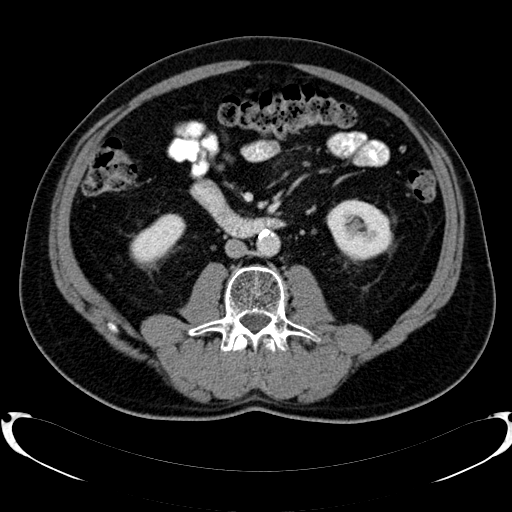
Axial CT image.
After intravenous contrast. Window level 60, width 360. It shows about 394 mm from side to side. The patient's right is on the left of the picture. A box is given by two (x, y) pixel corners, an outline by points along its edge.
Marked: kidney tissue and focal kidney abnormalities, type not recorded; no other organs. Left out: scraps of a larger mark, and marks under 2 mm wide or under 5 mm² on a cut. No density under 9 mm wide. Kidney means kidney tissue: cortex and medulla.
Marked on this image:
Right kidney tissue: (129, 212)-(188, 266), at the level of its lower pole. The left renal parenchyma is at (326, 199)-(392, 261), at the level of its lower pole.
No focal abnormality is marked in either kidney on this image.